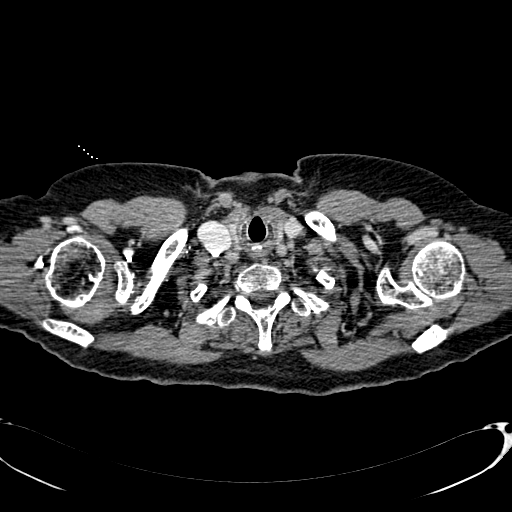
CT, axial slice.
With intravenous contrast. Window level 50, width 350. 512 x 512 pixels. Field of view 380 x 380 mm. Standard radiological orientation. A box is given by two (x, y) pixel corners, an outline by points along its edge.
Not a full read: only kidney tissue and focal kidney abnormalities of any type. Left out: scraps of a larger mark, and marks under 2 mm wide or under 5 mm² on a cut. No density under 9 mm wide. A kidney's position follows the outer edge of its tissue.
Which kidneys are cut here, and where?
This slice is about 26 cm above the level of the kidneys and shows no kidney.
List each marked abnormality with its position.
None.